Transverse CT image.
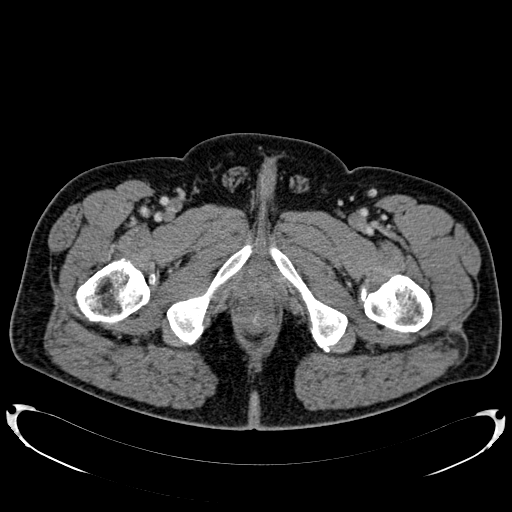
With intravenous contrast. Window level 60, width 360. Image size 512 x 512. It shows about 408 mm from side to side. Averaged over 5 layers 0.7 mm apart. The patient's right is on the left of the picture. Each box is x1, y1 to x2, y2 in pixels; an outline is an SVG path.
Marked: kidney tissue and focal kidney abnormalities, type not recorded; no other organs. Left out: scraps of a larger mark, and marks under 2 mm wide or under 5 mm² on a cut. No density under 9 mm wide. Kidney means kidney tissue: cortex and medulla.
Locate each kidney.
This slice is roughly 19 cm below the level of the kidneys and shows no kidney.
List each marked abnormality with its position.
None.